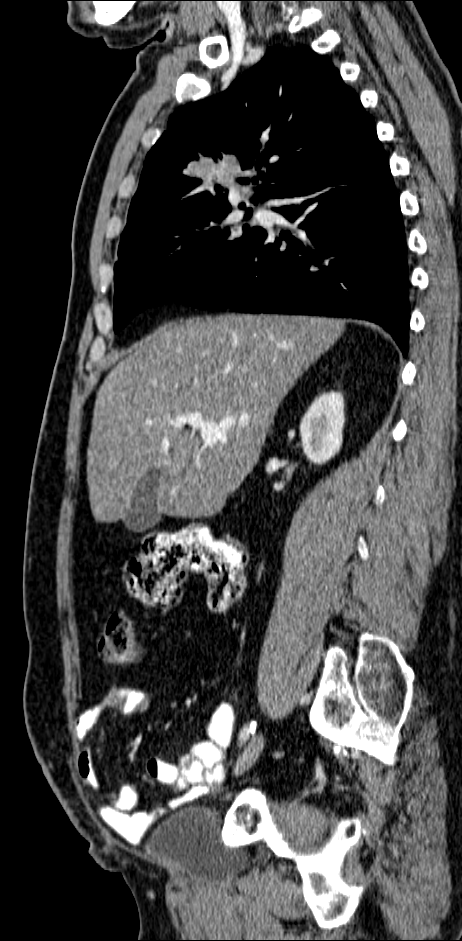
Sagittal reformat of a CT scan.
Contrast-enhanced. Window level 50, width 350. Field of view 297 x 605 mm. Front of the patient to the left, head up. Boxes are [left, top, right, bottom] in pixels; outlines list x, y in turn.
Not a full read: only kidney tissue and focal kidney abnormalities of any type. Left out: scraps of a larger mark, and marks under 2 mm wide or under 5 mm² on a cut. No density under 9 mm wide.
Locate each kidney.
Right kidney [298, 390, 345, 464].
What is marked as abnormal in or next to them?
No focal abnormality is marked in the right kidney on this image.